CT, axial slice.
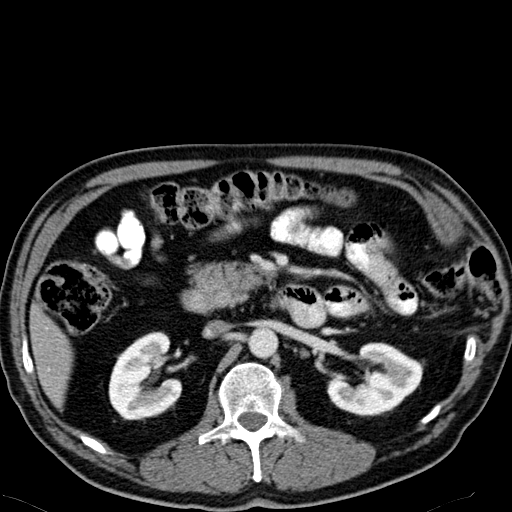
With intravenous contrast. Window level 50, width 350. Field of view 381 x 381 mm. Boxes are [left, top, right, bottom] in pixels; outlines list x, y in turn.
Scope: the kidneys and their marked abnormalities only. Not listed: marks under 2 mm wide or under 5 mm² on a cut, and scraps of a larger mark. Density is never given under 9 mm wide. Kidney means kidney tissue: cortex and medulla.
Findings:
Right kidney tissue: outline [152, 333, 163, 333, 167, 336, 169, 340, 169, 347, 168, 351, 164, 353, 160, 357, 160, 359, 154, 361, 151, 365, 151, 372, 149, 373, 148, 378, 143, 380, 141, 383, 142, 390, 154, 390, 167, 380, 179, 380, 181, 384, 181, 394, 179, 399, 163, 413, 150, 415, 149, 417, 144, 418, 126, 419, 122, 417, 114, 409, 112, 404, 111, 405, 111, 401, 109, 400, 109, 380, 111, 379, 114, 367, 116, 366, 117, 361, 122, 353, 137, 340, 141, 339, 142, 337, 151, 335]; the slice crosses its middle third. Left kidney tissue: outline [371, 343, 382, 343, 390, 345, 391, 347, 398, 349, 404, 355, 417, 361, 419, 365, 422, 367, 421, 383, 398, 406, 390, 411, 387, 411, 386, 413, 376, 415, 359, 415, 351, 413, 350, 411, 340, 409, 332, 402, 331, 397, 328, 394, 328, 384, 332, 379, 344, 380, 350, 386, 356, 388, 360, 386, 366, 386, 368, 383, 368, 378, 374, 372, 384, 371, 384, 368, 381, 364, 371, 363, 370, 361, 364, 359, 360, 355, 361, 347], cut through its middle third.
Right renal focal abnormality, at [171, 392, 177, 397]; only its edge is cut here.
No focal abnormality is marked in the left kidney on this image.